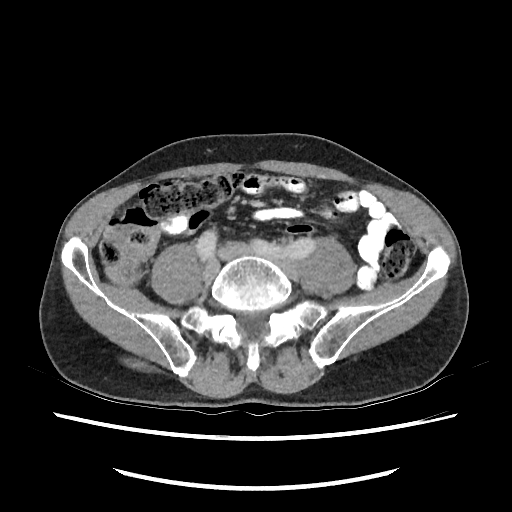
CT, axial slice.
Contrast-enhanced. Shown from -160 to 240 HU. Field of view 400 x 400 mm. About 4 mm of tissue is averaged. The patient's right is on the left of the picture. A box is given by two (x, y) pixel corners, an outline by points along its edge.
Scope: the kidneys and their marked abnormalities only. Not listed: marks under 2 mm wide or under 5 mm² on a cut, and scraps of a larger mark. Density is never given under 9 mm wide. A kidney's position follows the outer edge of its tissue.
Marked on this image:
This slice is about 6 cm below the level of the kidneys and shows no kidney.